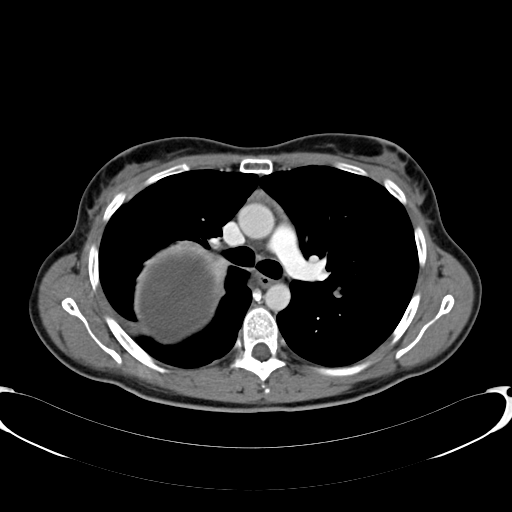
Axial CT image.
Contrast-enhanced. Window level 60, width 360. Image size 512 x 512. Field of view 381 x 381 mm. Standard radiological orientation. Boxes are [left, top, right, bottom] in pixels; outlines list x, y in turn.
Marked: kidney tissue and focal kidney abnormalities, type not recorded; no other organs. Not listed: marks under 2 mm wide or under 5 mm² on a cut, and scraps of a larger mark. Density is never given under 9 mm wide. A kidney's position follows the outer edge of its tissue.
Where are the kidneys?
The slice lies above the level of the kidneys, by roughly 15 cm; no kidney tissue is cut.
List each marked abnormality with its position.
None.